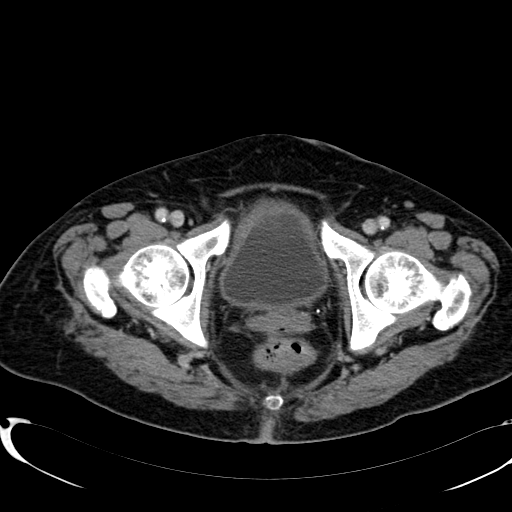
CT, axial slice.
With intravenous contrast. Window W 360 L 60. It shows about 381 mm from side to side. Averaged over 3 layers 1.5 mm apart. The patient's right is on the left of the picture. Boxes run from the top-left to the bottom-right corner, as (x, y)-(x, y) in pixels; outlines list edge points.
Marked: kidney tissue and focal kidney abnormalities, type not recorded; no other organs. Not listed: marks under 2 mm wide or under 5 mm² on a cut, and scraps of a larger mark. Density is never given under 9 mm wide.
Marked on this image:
This slice is about 16 cm below the level of the kidneys and shows no kidney.